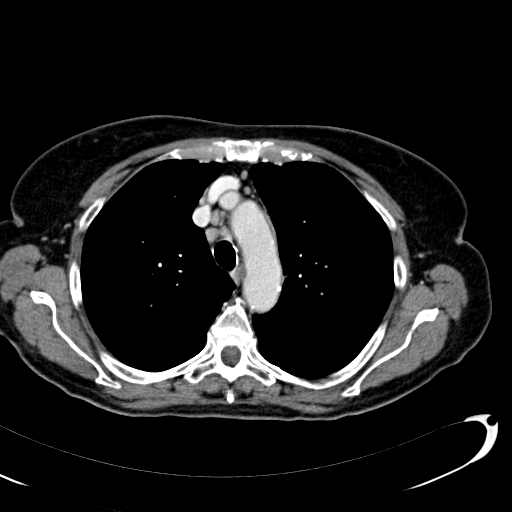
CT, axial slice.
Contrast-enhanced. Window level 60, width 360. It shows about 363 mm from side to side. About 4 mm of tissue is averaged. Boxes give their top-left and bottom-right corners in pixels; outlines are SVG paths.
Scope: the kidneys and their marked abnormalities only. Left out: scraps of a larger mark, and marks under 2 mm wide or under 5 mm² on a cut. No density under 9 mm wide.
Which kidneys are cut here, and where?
The slice lies above the level of the kidneys, by about 20 cm; no kidney tissue is cut.
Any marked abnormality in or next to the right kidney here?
No.
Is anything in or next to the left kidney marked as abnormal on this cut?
No.